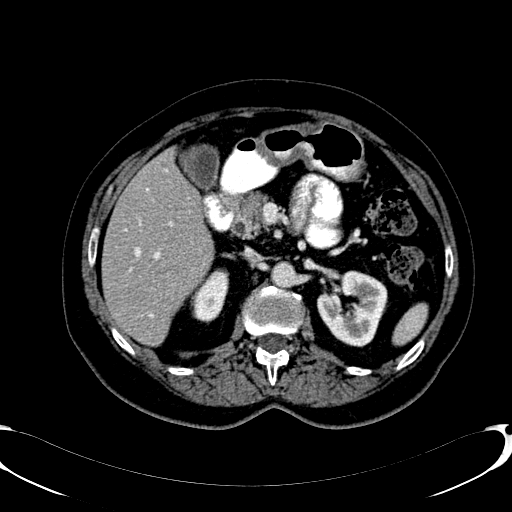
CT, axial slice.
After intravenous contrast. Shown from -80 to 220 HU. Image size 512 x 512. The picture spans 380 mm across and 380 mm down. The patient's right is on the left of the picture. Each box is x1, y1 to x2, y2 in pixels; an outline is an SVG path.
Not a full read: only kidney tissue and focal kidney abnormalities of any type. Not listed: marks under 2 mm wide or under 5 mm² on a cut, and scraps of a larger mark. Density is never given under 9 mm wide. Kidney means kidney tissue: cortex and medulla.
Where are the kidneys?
Right kidney tissue: outline M217 271L223 272L228 280V288L224 298L223 305L217 315L212 319L198 318L191 309V298L198 285L205 283L209 277Z, at the level of its upper pole. Left kidney tissue: outline M349 271H356L360 272L361 274L372 276L373 278L379 280L387 290V303L385 304L383 315L381 316L379 325L377 326L375 337L369 344L364 346L345 344L344 342L334 337L329 328L323 322L321 315L318 311L317 301L319 296L322 294H329L332 296H337L340 299L342 310L345 313H350L351 315L352 314V305L357 301L356 297L351 295H345L341 290L340 281L341 275Z, at the level of its mid portion.
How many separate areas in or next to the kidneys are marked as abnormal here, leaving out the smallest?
None.
No focal abnormality is marked in either kidney on this image.